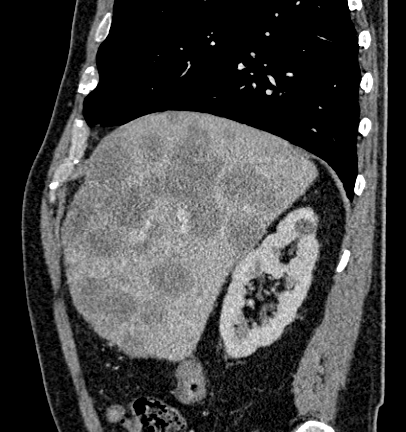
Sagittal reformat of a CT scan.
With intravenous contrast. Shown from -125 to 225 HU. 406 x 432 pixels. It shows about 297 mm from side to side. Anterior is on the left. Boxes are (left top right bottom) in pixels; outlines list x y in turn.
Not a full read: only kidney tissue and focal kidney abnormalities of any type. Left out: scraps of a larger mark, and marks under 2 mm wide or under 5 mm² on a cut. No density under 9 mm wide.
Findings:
The right renal parenchyma is at (218 207 321 361).
- The right kidney has an abnormality of 17 by 14 mm, posterior upper pole, at (294 217 315 243); average density 30 HU, hypodense to the adjacent parenchyma (125 HU).